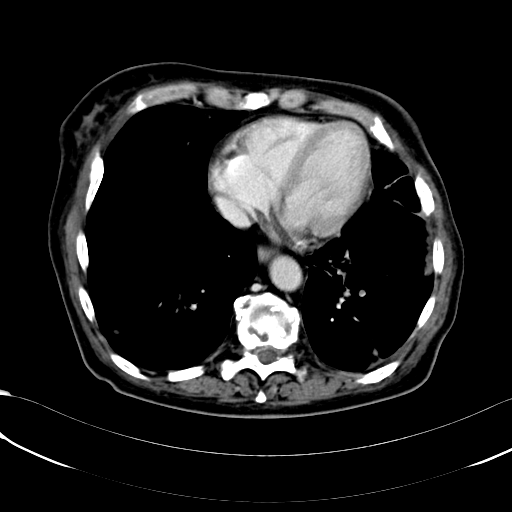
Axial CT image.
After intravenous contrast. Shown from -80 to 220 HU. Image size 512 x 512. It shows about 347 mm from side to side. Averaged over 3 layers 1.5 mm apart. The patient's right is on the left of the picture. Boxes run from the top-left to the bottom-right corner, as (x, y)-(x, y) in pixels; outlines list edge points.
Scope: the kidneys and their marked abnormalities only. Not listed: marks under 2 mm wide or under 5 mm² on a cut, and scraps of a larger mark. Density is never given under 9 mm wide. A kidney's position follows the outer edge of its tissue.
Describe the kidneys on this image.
The slice lies above the level of the kidneys, by roughly 5 cm; no kidney tissue is cut.